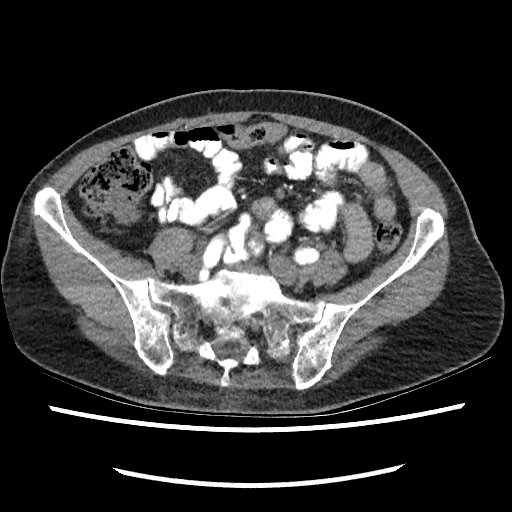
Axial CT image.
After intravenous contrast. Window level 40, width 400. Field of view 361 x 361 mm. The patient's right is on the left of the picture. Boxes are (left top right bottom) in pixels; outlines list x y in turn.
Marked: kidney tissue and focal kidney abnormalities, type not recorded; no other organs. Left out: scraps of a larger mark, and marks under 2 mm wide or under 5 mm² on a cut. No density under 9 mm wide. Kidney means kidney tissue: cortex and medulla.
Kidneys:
This slice is about 3 cm below the level of the kidneys and shows no kidney.